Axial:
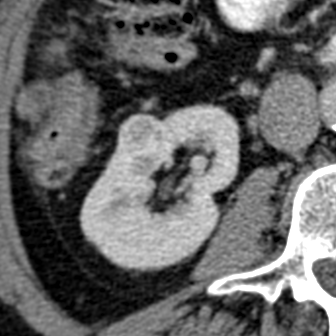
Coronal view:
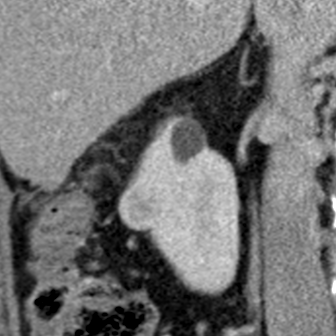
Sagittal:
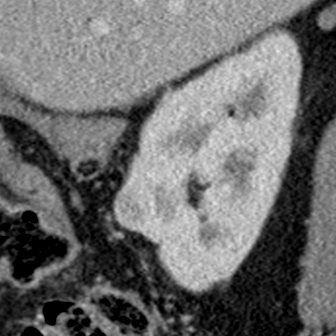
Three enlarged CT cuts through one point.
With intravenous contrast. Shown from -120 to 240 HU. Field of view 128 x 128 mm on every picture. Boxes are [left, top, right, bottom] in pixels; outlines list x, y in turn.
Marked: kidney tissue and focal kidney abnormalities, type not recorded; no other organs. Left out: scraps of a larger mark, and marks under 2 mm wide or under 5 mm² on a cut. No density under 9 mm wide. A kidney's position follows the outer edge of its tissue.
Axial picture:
Right kidney tissue: outline [206, 104, 219, 106, 222, 110, 228, 110, 234, 116, 240, 128, 240, 169, 237, 173, 236, 179, 232, 177, 224, 188, 216, 190, 211, 194, 211, 199, 220, 216, 213, 234, 186, 257, 169, 265, 154, 270, 147, 268, 137, 270, 122, 266, 105, 255, 94, 241, 84, 234, 82, 229, 82, 205, 85, 203, 95, 181, 109, 168, 117, 154, 124, 127, 128, 127, 128, 131, 132, 137, 138, 143, 140, 143, 151, 133, 151, 123, 148, 117, 162, 120, 168, 114, 172, 114, 178, 110, 183, 110, 188, 106].
10 x 8 mm focal abnormality of the right kidney, anterior part, outline [137, 120, 149, 120, 151, 122, 152, 127, 151, 134, 142, 143, 135, 142, 128, 132, 129, 126].
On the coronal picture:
Right kidney tissue: outline [185, 111, 195, 115, 196, 119, 194, 121, 181, 121, 177, 123, 171, 131, 171, 144, 176, 159, 181, 163, 185, 163, 203, 148, 210, 147, 214, 149, 233, 168, 238, 192, 238, 200, 240, 205, 240, 248, 236, 276, 224, 290, 213, 294, 201, 292, 187, 283, 175, 269, 171, 261, 149, 237, 138, 233, 128, 226, 124, 213, 125, 212, 120, 208, 120, 202, 124, 192, 132, 184, 144, 160, 143, 152, 148, 146, 153, 133, 158, 128, 166, 127, 176, 114].
The right kidney has a focal abnormality of 10 x 8 mm, lateral part, outline [137, 201, 145, 201, 149, 203, 153, 210, 148, 217, 147, 221, 143, 223, 134, 223, 131, 220, 130, 215, 126, 210, 126, 206, 128, 204]. Focal abnormality of the right kidney, 17 x 15 mm, outline [182, 120, 199, 122, 208, 134, 207, 146, 185, 164, 181, 164, 176, 161, 173, 155, 170, 142, 171, 130, 173, 126, 177, 122].
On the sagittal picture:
Right kidney tissue: outline [276, 31, 286, 31, 293, 35, 301, 61, 301, 79, 290, 125, 290, 134, 292, 140, 290, 155, 283, 168, 278, 188, 272, 201, 266, 222, 244, 262, 230, 275, 207, 291, 193, 292, 186, 290, 173, 280, 155, 253, 151, 243, 146, 238, 134, 235, 121, 227, 120, 219, 129, 223, 136, 222, 139, 219, 140, 213, 144, 209, 139, 205, 127, 200, 123, 200, 117, 203, 117, 195, 123, 186, 135, 159, 136, 153, 141, 146, 143, 128, 162, 101, 181, 85, 203, 75, 227, 58, 250, 48, 269, 33].
Focal abnormality of the right kidney, anterior lower pole, 10 x 9 mm, outline [122, 200, 129, 200, 134, 203, 137, 203, 144, 208, 144, 211, 140, 215, 140, 218, 138, 222, 127, 223, 123, 220, 119, 210, 119, 203].
Axial [126, 118, 154, 145], coronal [124, 199, 155, 225] and sagittal [117, 198, 146, 225] show the same focal abnormality: right kidney, anterior lower pole, 10 mm wide, 9 mm deep and 9 mm tall on these cuts.